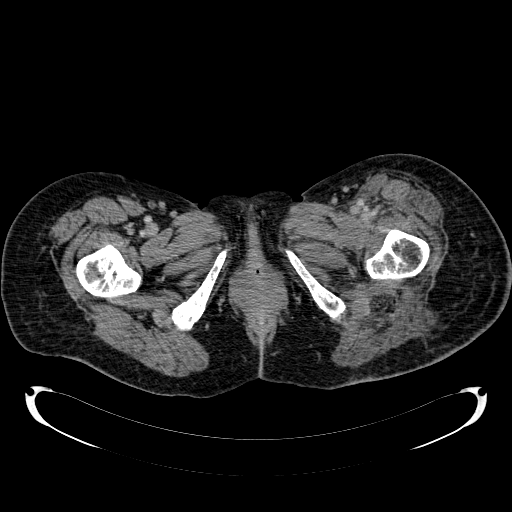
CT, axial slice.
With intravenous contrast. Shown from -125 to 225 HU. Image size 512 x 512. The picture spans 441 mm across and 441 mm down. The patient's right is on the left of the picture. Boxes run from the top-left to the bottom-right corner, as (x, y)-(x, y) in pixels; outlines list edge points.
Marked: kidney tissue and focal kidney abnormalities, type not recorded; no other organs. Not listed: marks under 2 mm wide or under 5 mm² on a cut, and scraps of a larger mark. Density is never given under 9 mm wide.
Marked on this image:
No kidney is on this slice, which lies roughly 17 cm below the level of the kidneys.